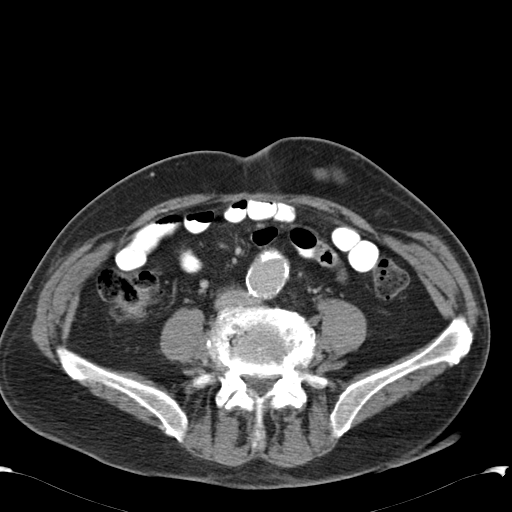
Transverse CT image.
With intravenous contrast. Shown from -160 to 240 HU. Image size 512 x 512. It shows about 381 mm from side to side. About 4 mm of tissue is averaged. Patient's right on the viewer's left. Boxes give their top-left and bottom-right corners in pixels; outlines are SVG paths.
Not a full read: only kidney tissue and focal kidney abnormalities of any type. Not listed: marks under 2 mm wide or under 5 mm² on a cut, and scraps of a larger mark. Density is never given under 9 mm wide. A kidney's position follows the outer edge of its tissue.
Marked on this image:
This slice is roughly 4 cm below the level of the kidneys and shows no kidney.